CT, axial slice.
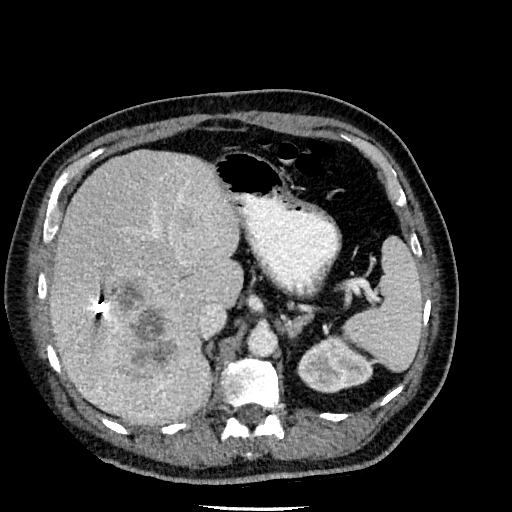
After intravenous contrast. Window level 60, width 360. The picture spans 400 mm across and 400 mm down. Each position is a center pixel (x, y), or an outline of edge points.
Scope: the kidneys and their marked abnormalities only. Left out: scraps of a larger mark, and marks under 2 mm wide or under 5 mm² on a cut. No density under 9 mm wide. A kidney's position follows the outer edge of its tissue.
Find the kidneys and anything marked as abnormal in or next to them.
The right kidney is not seen on this cut. Left kidney tissue: outline (330, 339) (336, 339) (340, 341) (348, 349) (368, 363) (370, 367) (370, 375) (367, 380) (360, 384) (333, 392) (317, 391) (317, 389) (311, 387) (304, 381) (299, 373) (299, 366) (302, 359) (312, 349), at the level of its upper third.
No focal abnormality is recorded in the left kidney on this cut.